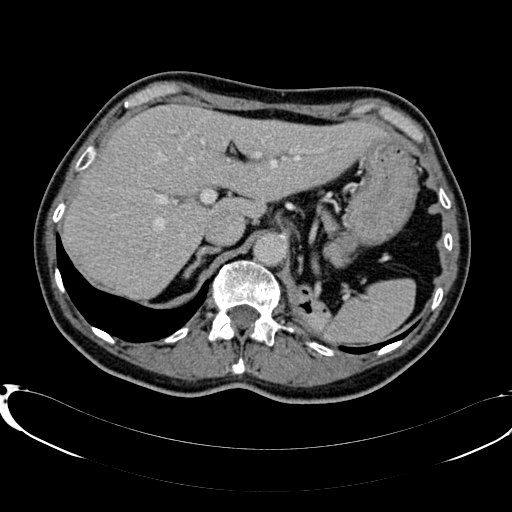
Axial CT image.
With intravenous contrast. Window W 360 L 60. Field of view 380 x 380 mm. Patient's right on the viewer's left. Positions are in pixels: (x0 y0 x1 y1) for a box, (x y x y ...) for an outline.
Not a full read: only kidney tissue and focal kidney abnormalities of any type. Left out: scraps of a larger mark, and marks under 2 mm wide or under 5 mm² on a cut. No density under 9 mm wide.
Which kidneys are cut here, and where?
No kidney is on this slice, which lies about 4 cm above the level of the kidney.
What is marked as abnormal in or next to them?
None.